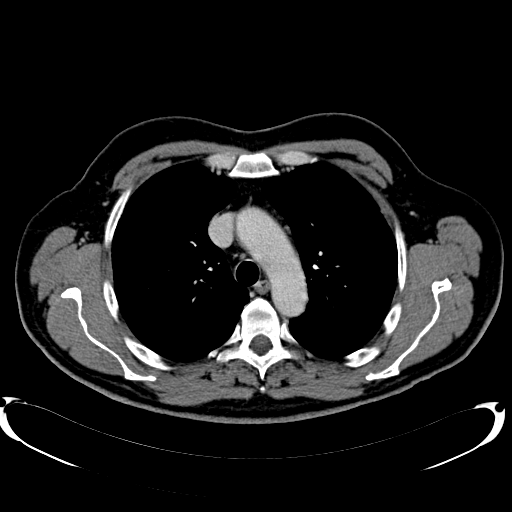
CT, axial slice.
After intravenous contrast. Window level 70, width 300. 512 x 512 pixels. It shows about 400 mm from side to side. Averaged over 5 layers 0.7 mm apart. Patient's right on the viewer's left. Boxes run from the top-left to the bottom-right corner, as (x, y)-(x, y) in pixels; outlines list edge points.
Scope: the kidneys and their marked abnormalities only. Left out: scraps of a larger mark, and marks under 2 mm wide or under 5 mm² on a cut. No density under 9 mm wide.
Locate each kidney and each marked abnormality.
The slice lies above the level of the kidneys, by about 17 cm; no kidney tissue is cut.